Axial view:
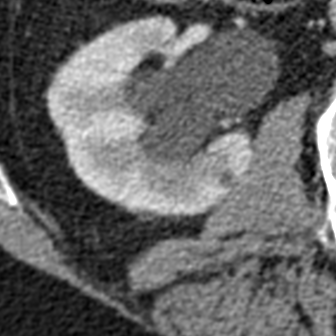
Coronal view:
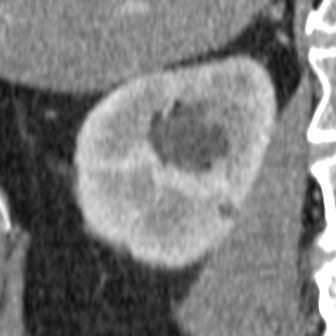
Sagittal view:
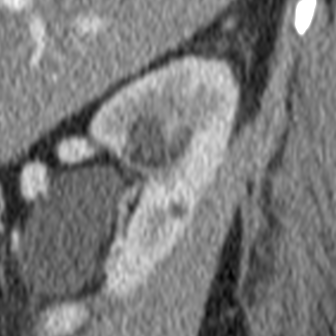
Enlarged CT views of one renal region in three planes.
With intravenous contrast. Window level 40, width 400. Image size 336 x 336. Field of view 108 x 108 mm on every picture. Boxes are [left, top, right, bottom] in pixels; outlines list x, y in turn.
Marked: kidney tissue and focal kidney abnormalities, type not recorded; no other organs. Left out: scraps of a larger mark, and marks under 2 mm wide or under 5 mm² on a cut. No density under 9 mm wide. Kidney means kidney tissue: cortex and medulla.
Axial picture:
Right kidney [45, 14, 260, 217], cut through its middle third.
| Finding | Site and notes | Size | Density | Location |
|---|---|---|---|---|
| focal lesion, right kidney | posteromedial part | 7 x 6 mm | - | [218, 166, 239, 191] |
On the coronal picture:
Right kidney [72, 48, 280, 274].
| Finding | Site and notes | Size | Density | Location |
|---|---|---|---|---|
| focal lesion, right kidney | medial part | 6 x 5 mm | - | [218, 199, 238, 220] |
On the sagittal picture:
Right kidney tissue: in two parts, outline [62, 303, 82, 304, 84, 308, 83, 315, 79, 323, 70, 334, 52, 335, 45, 332, 43, 328, 43, 319, 46, 313, 52, 308, 55, 308] and outline [188, 51, 198, 51, 205, 55, 217, 56, 231, 67, 237, 85, 237, 112, 231, 137, 226, 144, 220, 166, 216, 170, 212, 181, 205, 189, 200, 202, 194, 207, 193, 212, 188, 213, 186, 207, 182, 204, 175, 205, 171, 209, 170, 213, 174, 218, 184, 218, 186, 221, 179, 240, 160, 268, 140, 287, 125, 294, 113, 292, 105, 286, 104, 282, 106, 262, 110, 258, 113, 243, 125, 229, 140, 203, 145, 172, 160, 165, 166, 156, 162, 150, 164, 141, 159, 131, 160, 122, 154, 120, 138, 122, 128, 141, 135, 148, 129, 151, 116, 151, 104, 148, 101, 143, 93, 137, 93, 121, 104, 103, 109, 101, 112, 96, 126, 84, 132, 83, 144, 74, 152, 73, 161, 65, 168, 64].
| Finding | Site and notes | Size | Density | Location |
|---|---|---|---|---|
| focal lesion, right kidney | - | 6 x 5 mm | - | [167, 201, 189, 221] |
The focal lesion at [218, 166, 239, 191] (axial), [218, 199, 238, 220] (coronal) and [167, 201, 189, 221] (sagittal) is one and the same: right kidney, posteromedial part, at the junction of the middle third and upper third, transverse 5 mm, AP 7 mm, craniocaudal 5 mm.